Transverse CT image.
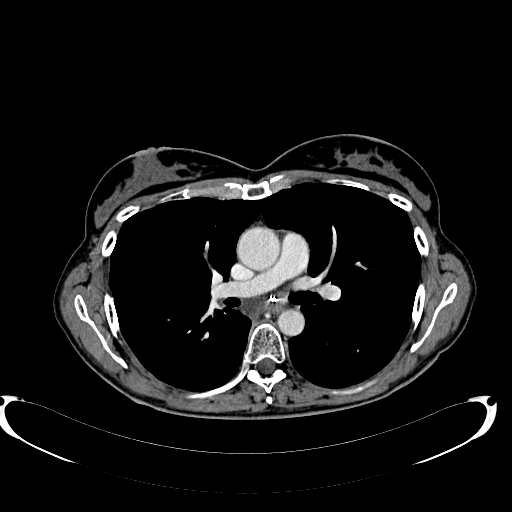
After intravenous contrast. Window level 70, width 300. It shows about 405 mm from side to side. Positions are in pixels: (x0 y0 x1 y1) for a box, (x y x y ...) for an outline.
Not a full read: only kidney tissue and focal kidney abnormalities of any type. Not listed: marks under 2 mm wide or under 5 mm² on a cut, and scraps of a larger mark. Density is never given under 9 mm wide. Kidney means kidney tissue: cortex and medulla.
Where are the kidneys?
No kidney is on this slice, which lies roughly 15 cm above the level of the kidney.
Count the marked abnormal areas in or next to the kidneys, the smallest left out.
None.